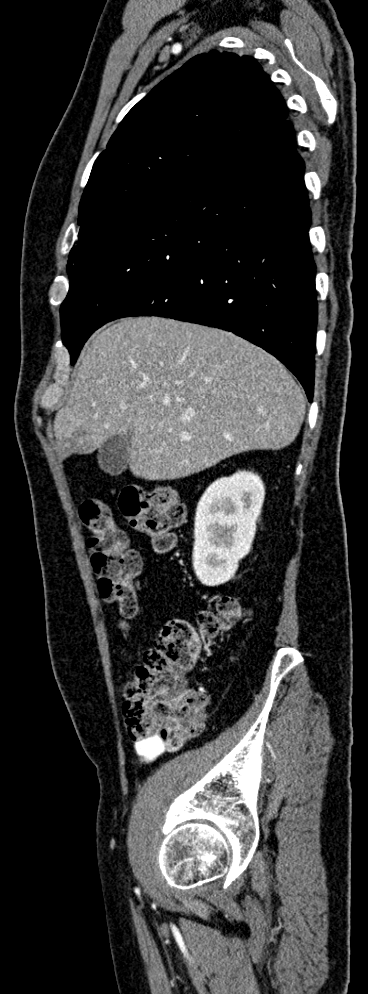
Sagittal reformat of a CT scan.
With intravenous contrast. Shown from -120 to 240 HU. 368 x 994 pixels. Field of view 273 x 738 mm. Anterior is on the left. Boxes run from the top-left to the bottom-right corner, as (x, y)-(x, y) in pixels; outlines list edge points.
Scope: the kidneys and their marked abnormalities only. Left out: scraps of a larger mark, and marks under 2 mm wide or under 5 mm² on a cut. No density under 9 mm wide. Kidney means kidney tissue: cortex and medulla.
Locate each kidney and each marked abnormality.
Right kidney (191, 470)-(267, 588).
The right kidney shows no marked abnormality here.